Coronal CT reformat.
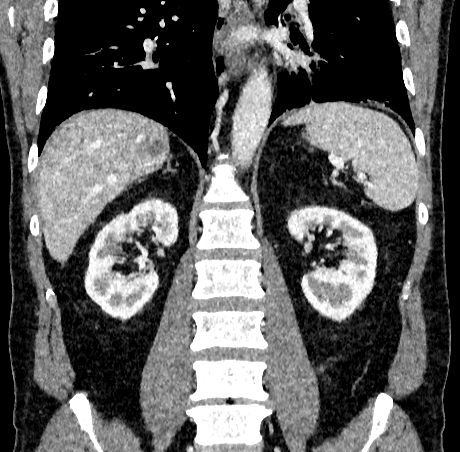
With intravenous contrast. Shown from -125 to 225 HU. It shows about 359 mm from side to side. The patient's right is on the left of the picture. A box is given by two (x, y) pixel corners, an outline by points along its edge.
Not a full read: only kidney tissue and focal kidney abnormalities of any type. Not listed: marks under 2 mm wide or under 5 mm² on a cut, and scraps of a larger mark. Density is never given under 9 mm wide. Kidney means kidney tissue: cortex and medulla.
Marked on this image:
Right kidney (83, 198)-(180, 323). Left kidney (285, 204)-(379, 323).
No focal abnormality is marked in either kidney on this image.